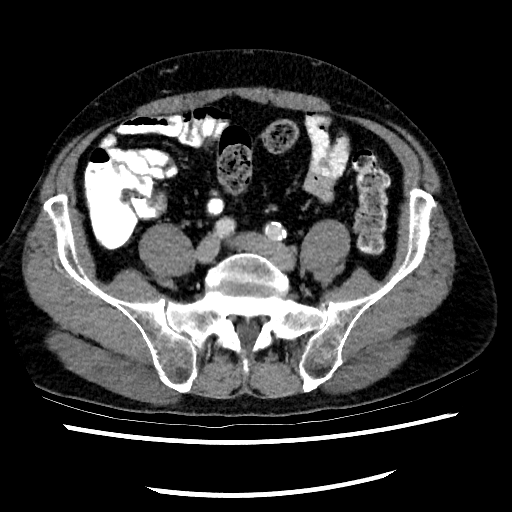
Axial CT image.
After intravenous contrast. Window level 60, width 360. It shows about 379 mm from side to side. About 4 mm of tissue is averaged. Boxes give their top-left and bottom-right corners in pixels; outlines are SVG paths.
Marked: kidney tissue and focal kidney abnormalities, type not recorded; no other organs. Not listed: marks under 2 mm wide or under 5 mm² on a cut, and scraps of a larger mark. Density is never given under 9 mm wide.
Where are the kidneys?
No kidney is on this slice, which lies roughly 8 cm below the level of the kidneys.
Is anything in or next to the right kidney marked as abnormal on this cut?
No.
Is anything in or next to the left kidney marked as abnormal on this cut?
No.